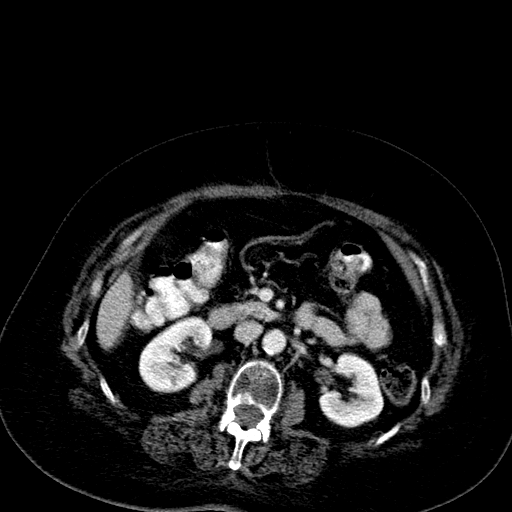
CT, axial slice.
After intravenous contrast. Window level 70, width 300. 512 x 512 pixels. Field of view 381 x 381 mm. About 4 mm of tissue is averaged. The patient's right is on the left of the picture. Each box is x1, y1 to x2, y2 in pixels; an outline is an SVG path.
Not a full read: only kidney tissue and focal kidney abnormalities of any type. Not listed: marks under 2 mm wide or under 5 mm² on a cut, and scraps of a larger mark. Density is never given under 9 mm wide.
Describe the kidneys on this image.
The right renal parenchyma is at x1=137 y1=316 x2=213 y2=396, at the level of its interpolar region. The left renal parenchyma is at x1=318 y1=353 x2=386 y2=429, at the level of its interpolar region.
No focal abnormality is marked in either kidney on this image.